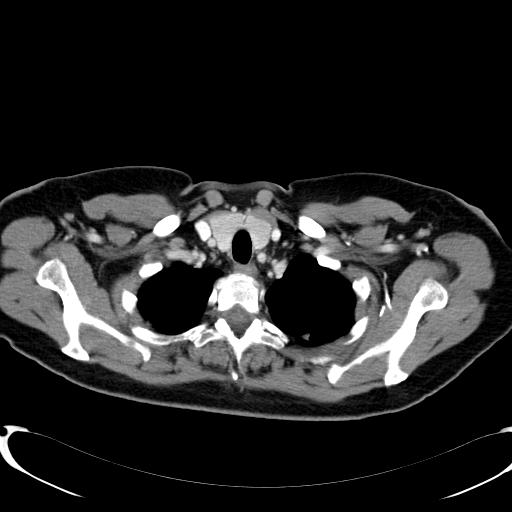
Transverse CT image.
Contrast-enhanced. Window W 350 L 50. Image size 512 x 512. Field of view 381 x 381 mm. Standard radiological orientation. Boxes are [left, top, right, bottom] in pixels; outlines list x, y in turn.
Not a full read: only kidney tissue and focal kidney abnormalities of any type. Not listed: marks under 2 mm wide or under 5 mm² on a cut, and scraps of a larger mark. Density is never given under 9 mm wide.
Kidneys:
This slice is about 24 cm above the level of the kidneys and shows no kidney.